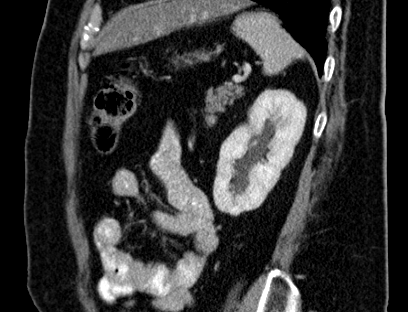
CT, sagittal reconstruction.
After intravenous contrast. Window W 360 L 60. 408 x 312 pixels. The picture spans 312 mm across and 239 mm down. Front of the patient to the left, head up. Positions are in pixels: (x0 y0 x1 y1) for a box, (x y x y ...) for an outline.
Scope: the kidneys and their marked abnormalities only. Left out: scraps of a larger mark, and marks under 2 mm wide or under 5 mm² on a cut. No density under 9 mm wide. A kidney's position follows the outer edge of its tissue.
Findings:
Left kidney tissue: (211 88 309 218).
No focal abnormality is marked in the left kidney on this image.